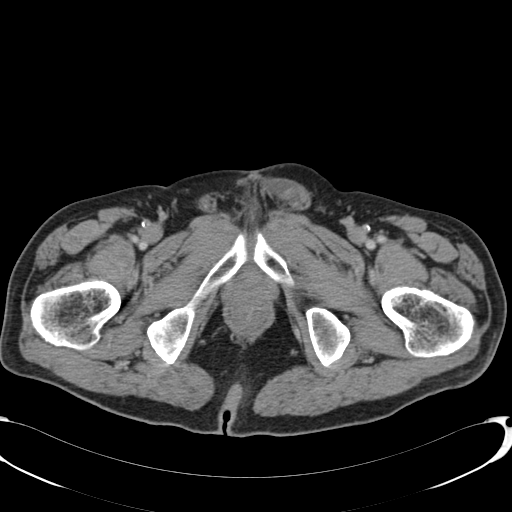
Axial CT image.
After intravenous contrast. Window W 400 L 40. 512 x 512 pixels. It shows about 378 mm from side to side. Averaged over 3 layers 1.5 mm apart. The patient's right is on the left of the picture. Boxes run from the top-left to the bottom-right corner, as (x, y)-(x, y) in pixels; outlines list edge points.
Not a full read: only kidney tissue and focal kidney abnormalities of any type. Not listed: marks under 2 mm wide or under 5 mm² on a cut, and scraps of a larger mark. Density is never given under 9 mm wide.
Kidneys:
No kidney is on this slice, which lies about 18 cm below the level of the kidneys.